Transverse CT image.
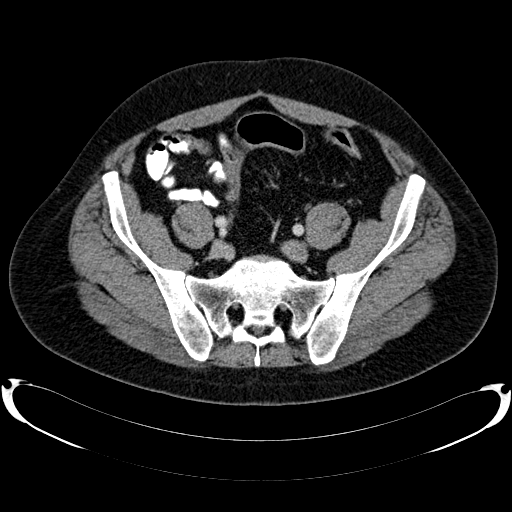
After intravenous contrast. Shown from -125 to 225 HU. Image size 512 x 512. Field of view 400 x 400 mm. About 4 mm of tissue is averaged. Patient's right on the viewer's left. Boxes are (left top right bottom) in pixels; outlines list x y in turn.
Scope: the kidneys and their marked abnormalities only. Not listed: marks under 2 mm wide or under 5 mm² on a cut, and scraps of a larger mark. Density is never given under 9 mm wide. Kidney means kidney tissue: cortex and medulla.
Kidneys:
This slice is about 10 cm below the level of the kidneys and shows no kidney.